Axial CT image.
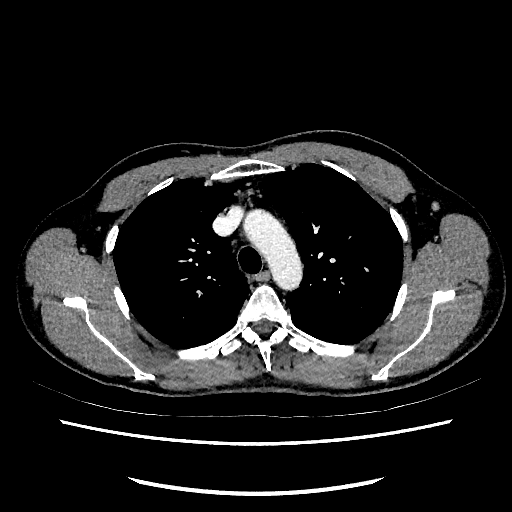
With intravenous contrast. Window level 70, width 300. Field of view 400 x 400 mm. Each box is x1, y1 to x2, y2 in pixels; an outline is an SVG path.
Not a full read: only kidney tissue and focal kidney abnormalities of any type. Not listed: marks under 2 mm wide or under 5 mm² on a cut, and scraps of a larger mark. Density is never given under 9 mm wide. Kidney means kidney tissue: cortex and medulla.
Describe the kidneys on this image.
This slice is roughly 21 cm above the level of the kidneys and shows no kidney.